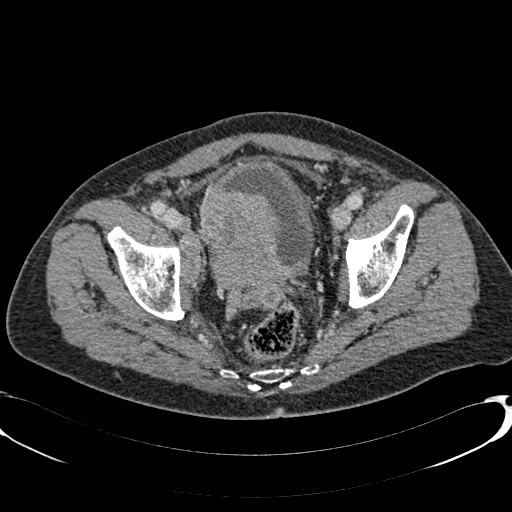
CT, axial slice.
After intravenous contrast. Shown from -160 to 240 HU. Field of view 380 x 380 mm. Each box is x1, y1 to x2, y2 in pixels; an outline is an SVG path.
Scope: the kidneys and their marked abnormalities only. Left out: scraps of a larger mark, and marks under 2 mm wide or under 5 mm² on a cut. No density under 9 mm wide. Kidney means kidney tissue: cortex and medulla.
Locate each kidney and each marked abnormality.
This slice is about 14 cm below the level of the kidneys and shows no kidney.